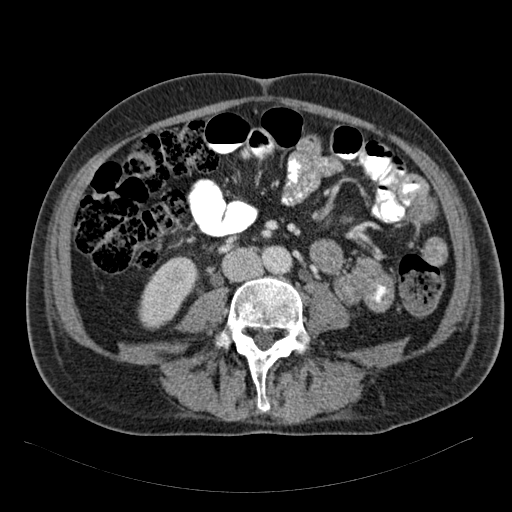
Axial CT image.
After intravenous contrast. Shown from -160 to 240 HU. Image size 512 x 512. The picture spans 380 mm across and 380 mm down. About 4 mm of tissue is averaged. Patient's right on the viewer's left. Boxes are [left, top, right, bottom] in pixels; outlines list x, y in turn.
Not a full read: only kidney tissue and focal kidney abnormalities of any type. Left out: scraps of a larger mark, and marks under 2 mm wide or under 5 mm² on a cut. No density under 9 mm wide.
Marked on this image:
Right kidney tissue: outline [180, 258, 187, 258, 194, 261, 196, 265, 195, 284, 191, 288, 191, 291, 187, 295, 172, 319, 155, 329, 145, 328, 141, 320, 141, 301, 147, 284, 158, 271, 167, 265, 165, 263, 172, 261, 170, 260]; the slice crosses its lower third. The left kidney is not seen on this cut.
The right kidney shows no marked focal lesion here.